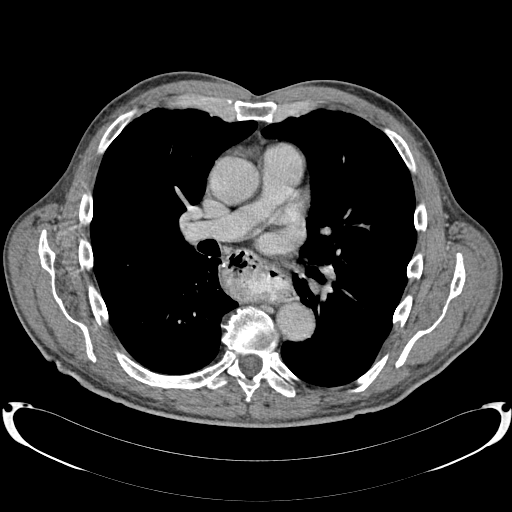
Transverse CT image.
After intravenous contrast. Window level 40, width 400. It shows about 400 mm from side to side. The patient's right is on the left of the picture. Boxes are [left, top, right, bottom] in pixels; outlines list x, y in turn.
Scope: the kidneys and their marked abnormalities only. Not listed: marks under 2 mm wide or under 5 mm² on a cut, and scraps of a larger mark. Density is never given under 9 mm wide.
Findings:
No kidney is on this slice, which lies roughly 9 cm above the level of the kidneys.